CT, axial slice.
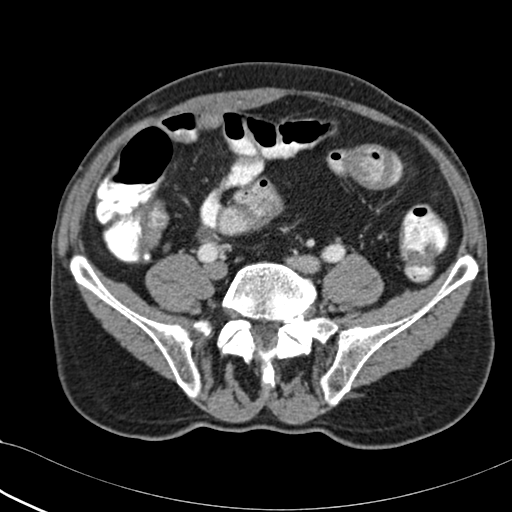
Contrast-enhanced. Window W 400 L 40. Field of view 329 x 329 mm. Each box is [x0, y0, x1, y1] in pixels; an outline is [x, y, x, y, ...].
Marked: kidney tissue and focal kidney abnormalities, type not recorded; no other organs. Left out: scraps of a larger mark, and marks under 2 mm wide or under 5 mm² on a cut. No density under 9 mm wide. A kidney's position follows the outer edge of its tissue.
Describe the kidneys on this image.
The slice lies below the level of the kidney, by roughly 6 cm; no kidney tissue is cut.